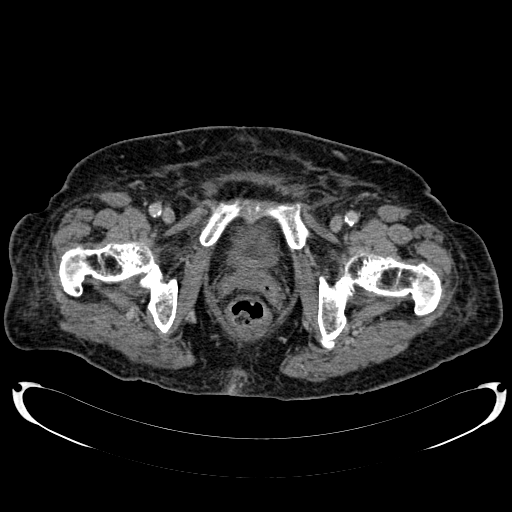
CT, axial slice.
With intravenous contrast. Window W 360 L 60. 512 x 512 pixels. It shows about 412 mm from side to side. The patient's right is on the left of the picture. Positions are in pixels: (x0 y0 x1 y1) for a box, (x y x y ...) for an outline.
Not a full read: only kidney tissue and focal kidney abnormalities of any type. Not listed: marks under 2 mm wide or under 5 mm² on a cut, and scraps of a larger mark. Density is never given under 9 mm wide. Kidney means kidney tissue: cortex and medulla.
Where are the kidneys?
The slice lies below the level of the kidneys, by roughly 18 cm; no kidney tissue is cut.
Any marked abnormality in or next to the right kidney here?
No.
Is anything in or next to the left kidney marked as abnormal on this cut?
No.